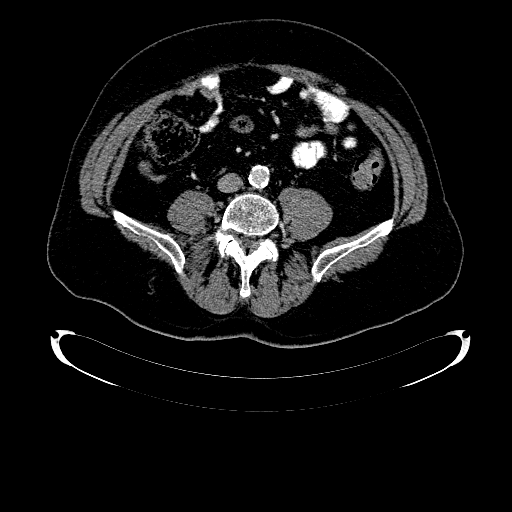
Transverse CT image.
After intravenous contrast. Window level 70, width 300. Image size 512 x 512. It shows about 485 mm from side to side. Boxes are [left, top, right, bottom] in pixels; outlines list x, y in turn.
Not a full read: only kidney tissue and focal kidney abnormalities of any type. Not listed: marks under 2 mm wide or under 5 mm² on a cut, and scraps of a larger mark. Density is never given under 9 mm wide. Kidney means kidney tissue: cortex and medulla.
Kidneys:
No kidney is on this slice, which lies less than 3 cm below the level of the kidneys.